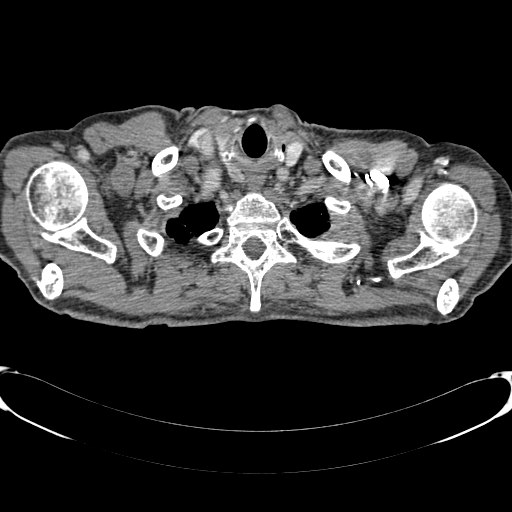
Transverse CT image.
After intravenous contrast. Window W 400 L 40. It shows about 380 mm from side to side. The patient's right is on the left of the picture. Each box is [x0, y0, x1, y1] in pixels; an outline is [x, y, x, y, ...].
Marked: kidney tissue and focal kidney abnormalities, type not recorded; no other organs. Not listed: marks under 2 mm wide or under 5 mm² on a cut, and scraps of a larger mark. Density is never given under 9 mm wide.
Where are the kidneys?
This slice is about 27 cm above the level of the kidneys and shows no kidney.
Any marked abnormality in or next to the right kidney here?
No.
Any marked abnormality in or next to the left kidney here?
No.